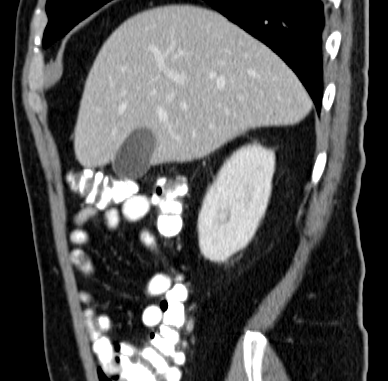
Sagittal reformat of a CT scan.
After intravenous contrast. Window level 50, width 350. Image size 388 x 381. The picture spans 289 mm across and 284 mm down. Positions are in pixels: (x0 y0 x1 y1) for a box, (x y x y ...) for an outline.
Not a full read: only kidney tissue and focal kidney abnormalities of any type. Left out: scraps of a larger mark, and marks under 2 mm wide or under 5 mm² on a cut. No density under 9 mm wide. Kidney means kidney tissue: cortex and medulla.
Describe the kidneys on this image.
Right kidney tissue: outline (251 145 257 145 270 150 274 154 274 174 266 211 254 232 251 240 246 246 225 261 211 261 204 257 201 252 199 243 198 221 202 203 209 186 213 183 226 161 235 152).
No focal abnormality is marked in the right kidney on this image.